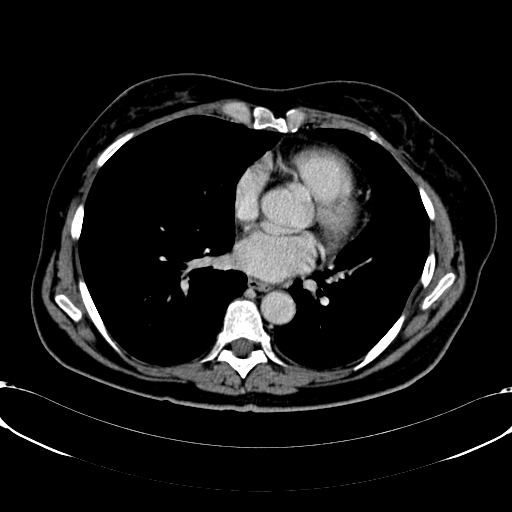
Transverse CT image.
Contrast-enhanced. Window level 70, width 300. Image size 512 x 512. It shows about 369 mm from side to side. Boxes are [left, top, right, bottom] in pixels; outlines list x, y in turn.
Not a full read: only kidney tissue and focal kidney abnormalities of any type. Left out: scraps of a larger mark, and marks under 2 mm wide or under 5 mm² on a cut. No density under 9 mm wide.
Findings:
This slice is about 10 cm above the level of the kidneys and shows no kidney.